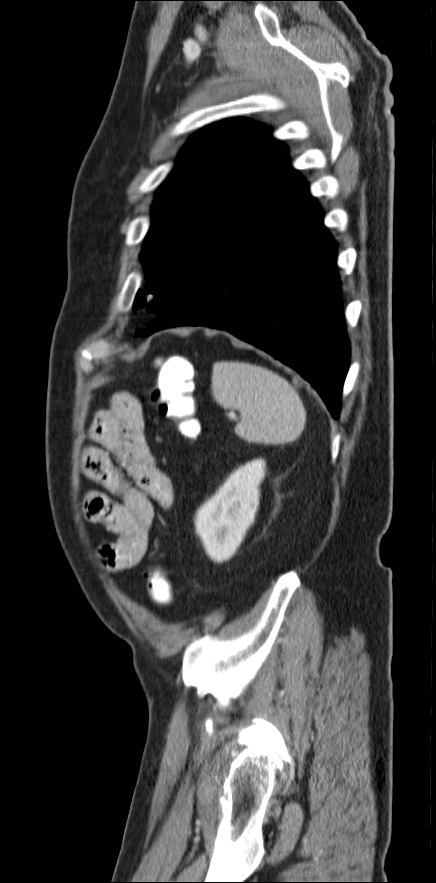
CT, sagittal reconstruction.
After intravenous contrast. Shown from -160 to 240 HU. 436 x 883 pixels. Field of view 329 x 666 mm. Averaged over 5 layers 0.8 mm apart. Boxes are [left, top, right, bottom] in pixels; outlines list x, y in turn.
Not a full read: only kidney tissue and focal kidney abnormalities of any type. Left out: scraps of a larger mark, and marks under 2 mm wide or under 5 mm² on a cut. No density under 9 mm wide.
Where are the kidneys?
Left kidney tissue: [193, 457, 268, 565].
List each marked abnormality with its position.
None to list on this cut.